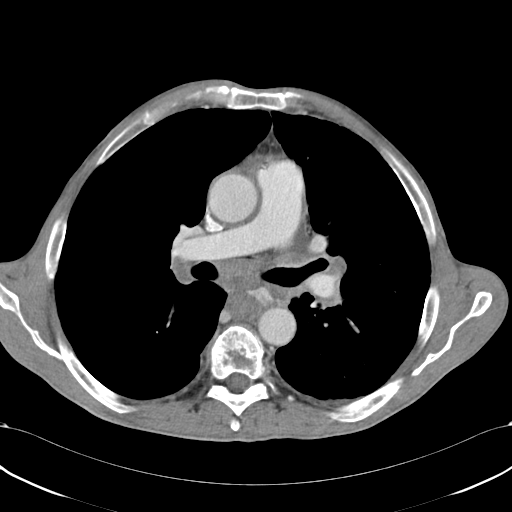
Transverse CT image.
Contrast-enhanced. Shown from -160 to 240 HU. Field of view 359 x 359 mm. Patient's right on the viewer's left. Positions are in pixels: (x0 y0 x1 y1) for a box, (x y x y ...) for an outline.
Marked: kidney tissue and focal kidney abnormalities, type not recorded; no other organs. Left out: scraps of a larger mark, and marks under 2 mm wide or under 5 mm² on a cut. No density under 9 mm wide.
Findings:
This slice is roughly 19 cm above the level of the kidney and shows no kidney.